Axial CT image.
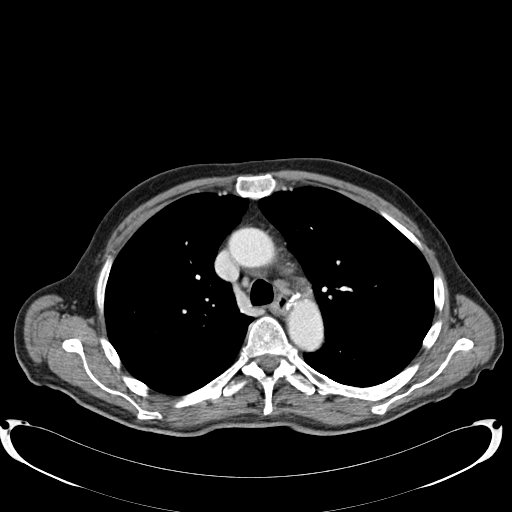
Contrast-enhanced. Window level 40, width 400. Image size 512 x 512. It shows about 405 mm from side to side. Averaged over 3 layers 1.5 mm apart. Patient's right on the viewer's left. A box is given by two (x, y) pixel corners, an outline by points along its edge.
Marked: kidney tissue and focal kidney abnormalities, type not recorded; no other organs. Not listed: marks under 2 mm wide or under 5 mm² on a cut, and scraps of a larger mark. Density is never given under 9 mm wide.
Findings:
This slice is roughly 20 cm above the level of the kidney and shows no kidney.